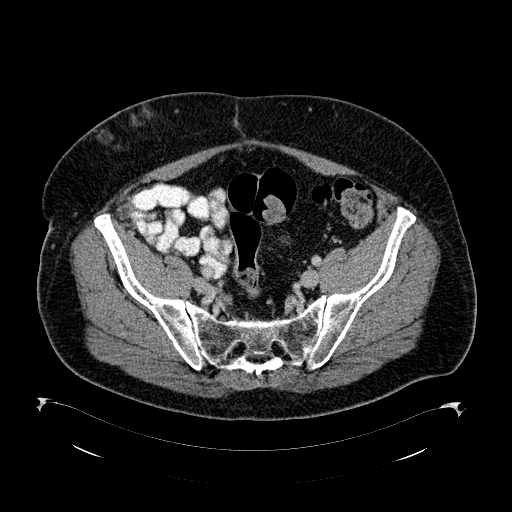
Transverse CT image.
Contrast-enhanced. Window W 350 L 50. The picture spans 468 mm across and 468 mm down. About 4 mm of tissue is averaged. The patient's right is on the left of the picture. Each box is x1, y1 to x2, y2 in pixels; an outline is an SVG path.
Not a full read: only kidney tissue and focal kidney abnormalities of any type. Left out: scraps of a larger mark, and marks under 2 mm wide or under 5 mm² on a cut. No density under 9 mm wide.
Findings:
The slice lies below the level of the kidneys, by about 13 cm; no kidney tissue is cut.